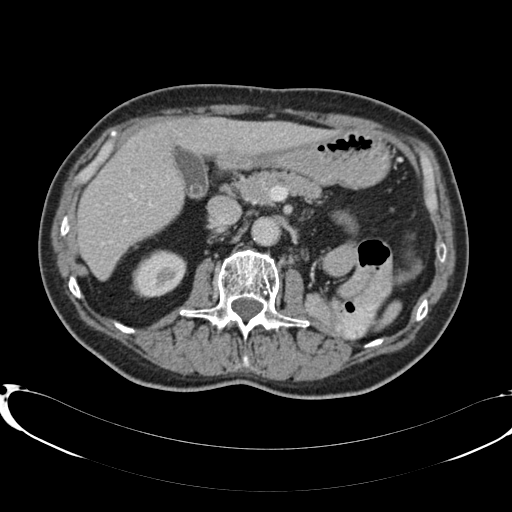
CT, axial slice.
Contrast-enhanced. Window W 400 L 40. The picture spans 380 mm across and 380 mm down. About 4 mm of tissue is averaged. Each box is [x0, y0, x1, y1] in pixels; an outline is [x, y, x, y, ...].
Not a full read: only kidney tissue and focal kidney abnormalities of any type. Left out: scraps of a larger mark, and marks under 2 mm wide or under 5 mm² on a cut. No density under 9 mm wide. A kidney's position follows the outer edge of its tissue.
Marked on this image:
Right kidney tissue: [131, 249, 188, 299], cut through its upper pole. No left kidney on this image.
No focal abnormality is marked in the right kidney on this image.